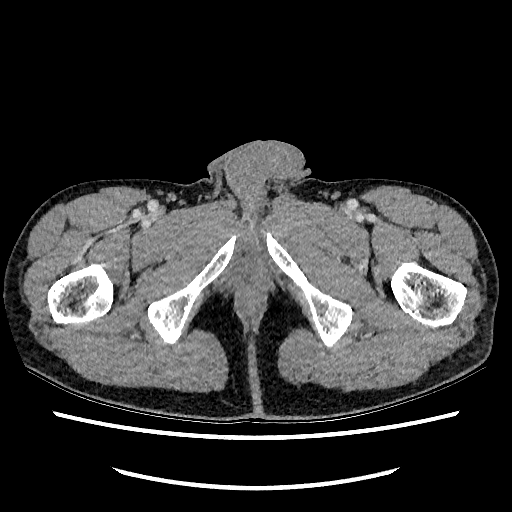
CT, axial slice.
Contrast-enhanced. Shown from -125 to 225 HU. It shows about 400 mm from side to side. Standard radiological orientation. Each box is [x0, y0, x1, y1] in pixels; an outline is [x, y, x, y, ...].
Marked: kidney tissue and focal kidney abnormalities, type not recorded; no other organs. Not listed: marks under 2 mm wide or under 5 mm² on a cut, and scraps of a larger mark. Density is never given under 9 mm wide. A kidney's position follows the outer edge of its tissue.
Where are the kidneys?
No kidney is on this slice, which lies about 24 cm below the level of the kidneys.
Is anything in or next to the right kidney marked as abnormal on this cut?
No.
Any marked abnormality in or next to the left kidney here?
No.